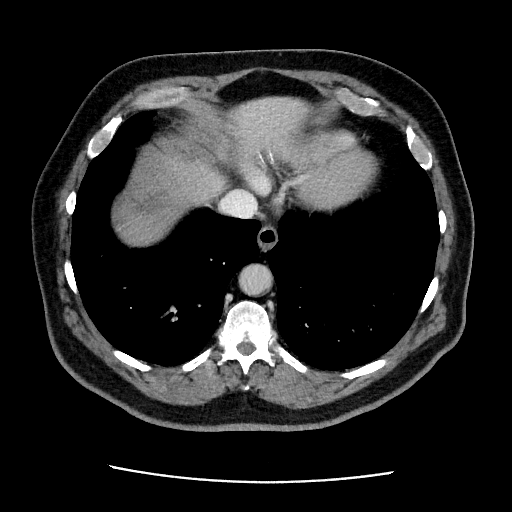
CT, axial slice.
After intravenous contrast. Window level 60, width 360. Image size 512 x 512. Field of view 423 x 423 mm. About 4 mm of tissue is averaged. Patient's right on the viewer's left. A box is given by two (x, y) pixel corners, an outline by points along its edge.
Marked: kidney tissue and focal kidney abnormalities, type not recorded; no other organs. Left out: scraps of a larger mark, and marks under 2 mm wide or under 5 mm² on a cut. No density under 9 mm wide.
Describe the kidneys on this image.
The slice lies above the level of the kidneys, by roughly 6 cm; no kidney tissue is cut.